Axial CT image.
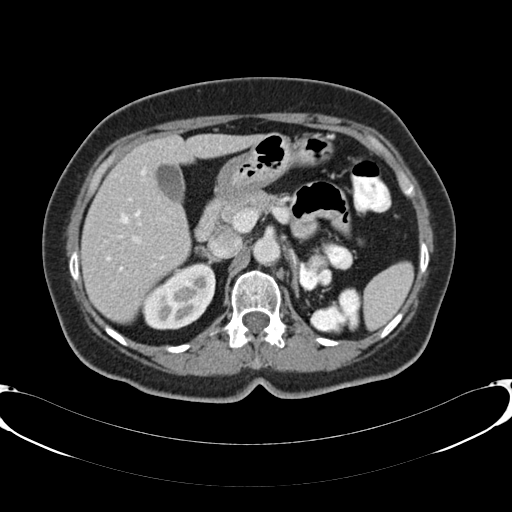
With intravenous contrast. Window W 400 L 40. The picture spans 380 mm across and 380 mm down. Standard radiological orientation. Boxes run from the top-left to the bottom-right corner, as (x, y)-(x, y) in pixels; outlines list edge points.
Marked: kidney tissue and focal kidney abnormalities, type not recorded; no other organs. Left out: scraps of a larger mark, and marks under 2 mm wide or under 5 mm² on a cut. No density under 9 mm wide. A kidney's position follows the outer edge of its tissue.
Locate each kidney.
The right renal parenchyma is at (141, 262)-(218, 331); the slice crosses its upper pole. The left kidney is not seen on this cut.
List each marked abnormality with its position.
The right kidney shows no marked lesion here.